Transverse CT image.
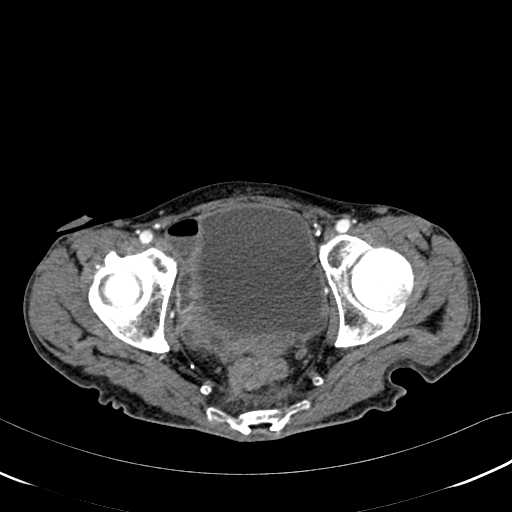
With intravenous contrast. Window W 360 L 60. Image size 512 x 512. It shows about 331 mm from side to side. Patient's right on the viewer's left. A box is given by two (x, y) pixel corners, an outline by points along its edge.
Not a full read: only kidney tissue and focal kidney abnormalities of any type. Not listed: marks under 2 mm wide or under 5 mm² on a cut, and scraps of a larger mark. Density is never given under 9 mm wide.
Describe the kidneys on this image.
This slice is about 17 cm below the level of the kidneys and shows no kidney.